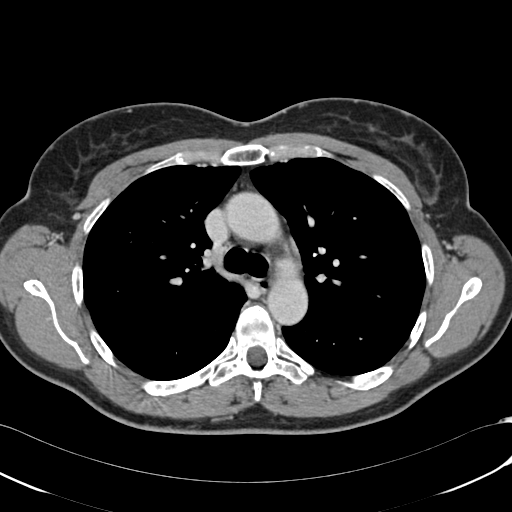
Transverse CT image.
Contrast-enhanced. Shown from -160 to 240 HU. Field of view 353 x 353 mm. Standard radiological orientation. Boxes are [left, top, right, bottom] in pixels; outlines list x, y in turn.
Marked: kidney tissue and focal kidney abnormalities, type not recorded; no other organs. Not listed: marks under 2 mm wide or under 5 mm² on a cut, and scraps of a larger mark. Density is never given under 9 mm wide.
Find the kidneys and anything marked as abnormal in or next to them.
The slice lies above the level of the kidneys, by about 18 cm; no kidney tissue is cut.